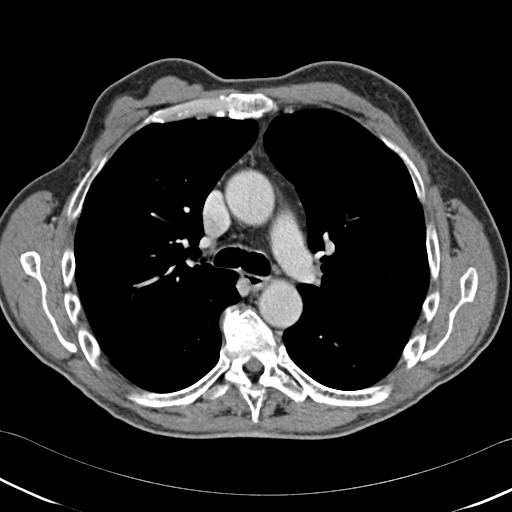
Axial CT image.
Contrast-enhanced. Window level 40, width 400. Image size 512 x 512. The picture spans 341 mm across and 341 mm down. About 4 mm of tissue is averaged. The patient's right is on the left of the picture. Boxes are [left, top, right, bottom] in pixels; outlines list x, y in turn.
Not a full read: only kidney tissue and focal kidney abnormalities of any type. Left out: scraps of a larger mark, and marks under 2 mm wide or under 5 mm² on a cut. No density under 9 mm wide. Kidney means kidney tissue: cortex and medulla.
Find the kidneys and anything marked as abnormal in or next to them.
The slice lies above the level of the kidneys, by about 15 cm; no kidney tissue is cut.